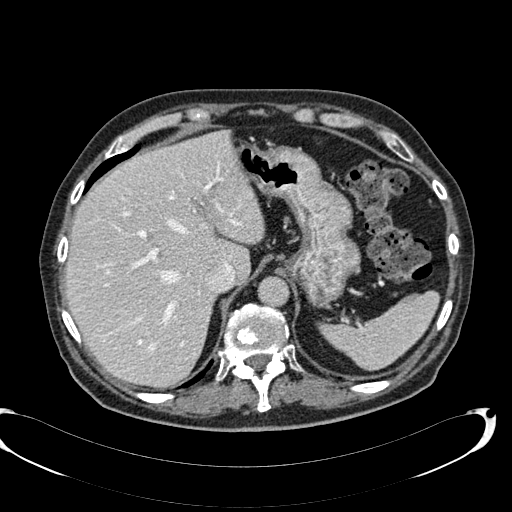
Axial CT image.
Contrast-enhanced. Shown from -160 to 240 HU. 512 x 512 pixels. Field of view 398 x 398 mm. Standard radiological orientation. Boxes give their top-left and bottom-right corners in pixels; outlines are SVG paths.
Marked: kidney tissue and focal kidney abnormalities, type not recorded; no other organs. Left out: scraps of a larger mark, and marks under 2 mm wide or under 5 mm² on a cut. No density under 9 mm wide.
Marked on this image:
The slice lies above the level of the kidneys, by roughly 3 cm; no kidney tissue is cut.